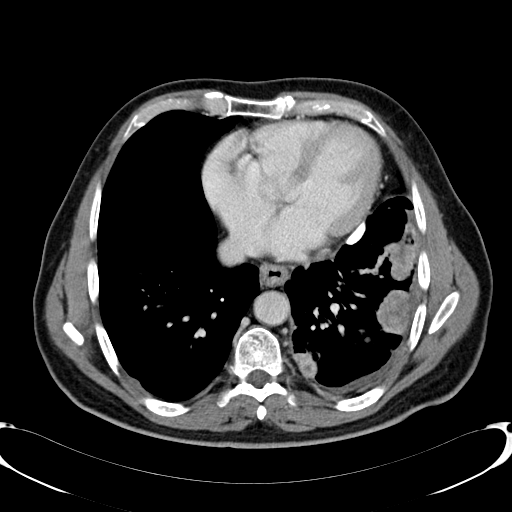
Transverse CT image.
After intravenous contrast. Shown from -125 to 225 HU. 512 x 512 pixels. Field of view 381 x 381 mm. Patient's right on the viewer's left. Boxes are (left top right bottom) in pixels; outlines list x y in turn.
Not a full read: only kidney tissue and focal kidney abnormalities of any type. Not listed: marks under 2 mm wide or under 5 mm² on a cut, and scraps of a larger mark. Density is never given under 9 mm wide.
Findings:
The slice lies above the level of the kidneys, by about 11 cm; no kidney tissue is cut.